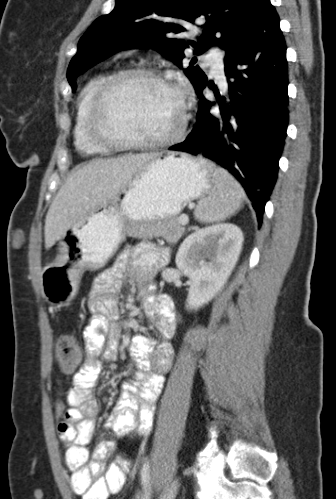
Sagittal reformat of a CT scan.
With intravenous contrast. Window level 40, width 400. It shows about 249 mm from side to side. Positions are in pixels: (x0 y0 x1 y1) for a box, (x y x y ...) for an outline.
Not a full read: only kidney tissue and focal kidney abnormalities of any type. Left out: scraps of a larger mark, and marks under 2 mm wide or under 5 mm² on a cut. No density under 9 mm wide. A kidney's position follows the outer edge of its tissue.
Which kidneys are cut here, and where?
The left renal parenchyma is at (173 221 245 312).
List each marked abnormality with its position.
No focal abnormality is recorded in the left kidney on this cut.